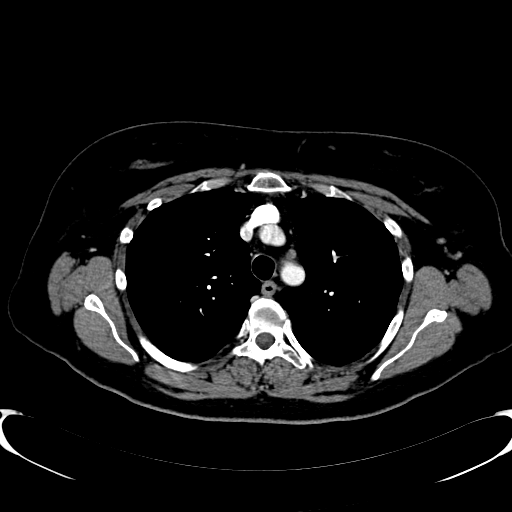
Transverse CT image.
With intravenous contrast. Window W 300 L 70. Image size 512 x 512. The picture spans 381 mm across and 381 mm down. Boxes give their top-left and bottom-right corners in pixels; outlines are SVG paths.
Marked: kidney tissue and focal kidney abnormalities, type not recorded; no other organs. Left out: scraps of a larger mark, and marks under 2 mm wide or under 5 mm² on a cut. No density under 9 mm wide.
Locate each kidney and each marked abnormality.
The slice lies above the level of the kidneys, by about 21 cm; no kidney tissue is cut.